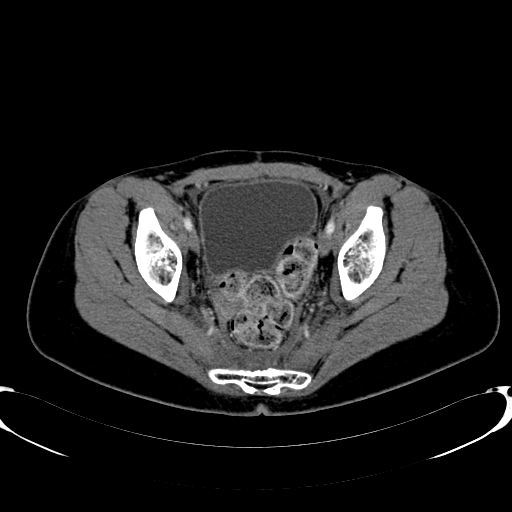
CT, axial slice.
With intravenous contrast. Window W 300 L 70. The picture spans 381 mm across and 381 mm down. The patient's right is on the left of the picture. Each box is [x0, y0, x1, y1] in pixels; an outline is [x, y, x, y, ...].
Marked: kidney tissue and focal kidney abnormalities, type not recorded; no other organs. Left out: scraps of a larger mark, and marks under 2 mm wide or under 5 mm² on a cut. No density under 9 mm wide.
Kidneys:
The slice lies below the level of the kidneys, by roughly 12 cm; no kidney tissue is cut.